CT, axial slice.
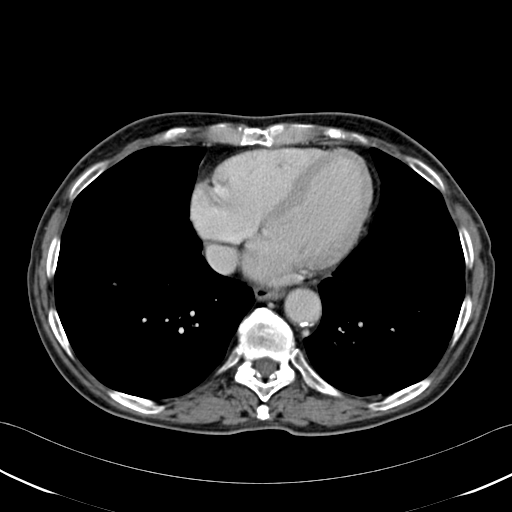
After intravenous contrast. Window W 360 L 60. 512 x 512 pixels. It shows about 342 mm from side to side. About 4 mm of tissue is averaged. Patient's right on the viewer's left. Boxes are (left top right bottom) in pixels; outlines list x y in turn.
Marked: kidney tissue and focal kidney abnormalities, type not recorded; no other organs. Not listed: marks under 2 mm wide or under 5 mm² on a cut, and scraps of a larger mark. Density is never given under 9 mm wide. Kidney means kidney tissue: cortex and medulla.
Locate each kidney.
This slice is about 8 cm above the level of the kidneys and shows no kidney.
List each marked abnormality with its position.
None.